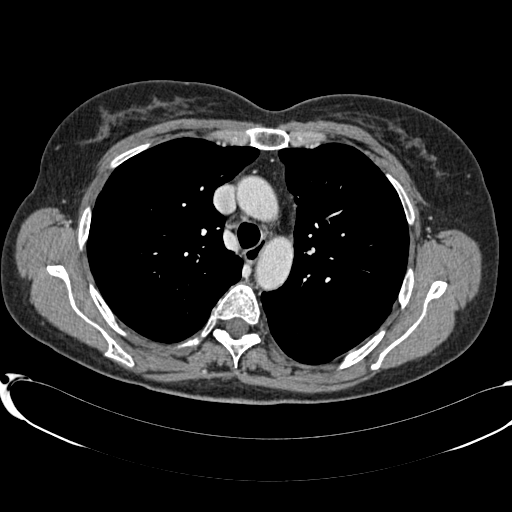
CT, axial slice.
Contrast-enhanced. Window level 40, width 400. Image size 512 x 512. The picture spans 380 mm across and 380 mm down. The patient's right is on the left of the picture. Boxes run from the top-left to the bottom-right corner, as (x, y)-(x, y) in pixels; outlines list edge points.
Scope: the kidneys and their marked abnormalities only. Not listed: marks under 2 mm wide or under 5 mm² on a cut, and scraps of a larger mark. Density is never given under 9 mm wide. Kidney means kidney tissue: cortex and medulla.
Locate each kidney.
This slice is roughly 21 cm above the level of the kidneys and shows no kidney.
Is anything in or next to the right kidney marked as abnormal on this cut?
No.
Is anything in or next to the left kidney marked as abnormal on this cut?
No.